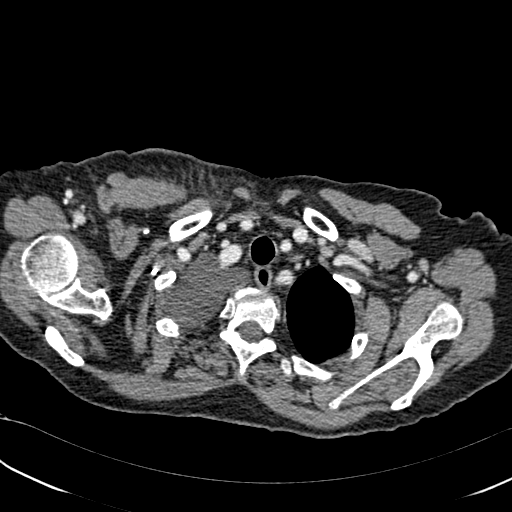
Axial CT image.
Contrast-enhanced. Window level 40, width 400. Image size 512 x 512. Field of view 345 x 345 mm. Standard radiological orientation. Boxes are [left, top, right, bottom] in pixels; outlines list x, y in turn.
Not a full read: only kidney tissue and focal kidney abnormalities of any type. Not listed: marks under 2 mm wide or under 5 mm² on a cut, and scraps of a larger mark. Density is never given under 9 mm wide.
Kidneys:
This slice is roughly 24 cm above the level of the kidney and shows no kidney.